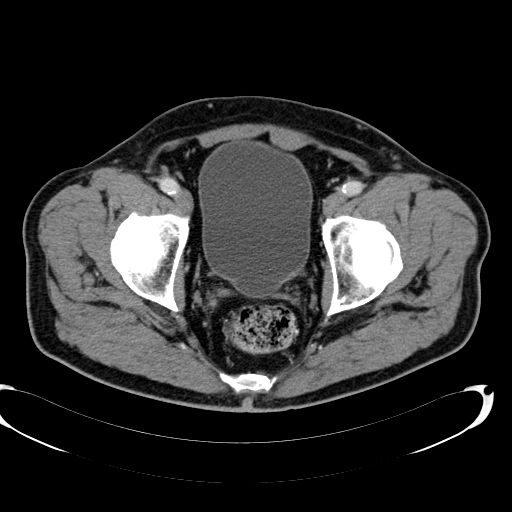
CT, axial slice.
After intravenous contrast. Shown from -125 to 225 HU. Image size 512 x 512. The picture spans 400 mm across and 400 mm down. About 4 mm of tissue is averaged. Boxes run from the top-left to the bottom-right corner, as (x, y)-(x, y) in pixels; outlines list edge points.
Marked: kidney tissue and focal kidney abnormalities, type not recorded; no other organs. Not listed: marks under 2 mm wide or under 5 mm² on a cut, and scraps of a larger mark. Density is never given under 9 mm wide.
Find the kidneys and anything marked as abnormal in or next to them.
No kidney is on this slice, which lies roughly 15 cm below the level of the kidney.